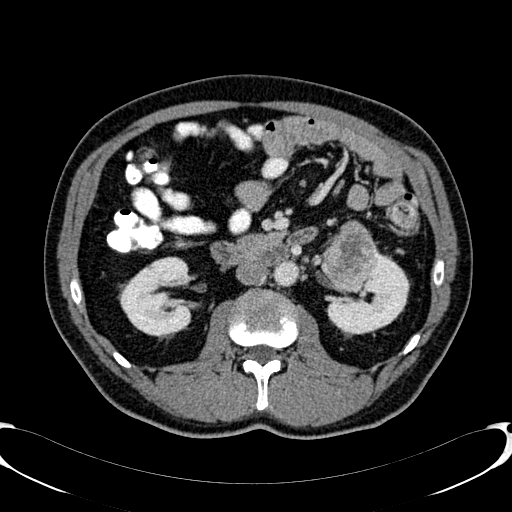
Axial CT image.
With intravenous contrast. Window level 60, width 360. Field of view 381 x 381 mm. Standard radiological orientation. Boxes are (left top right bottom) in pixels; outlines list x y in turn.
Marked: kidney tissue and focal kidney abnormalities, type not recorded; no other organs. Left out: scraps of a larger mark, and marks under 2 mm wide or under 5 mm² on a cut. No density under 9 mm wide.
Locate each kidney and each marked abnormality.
Right kidney tissue: outline (164 258 178 258 182 260 187 267 187 274 182 281 170 281 159 286 156 290 166 298 165 308 168 312 171 313 176 310 180 305 185 305 188 307 191 318 189 324 183 330 168 336 156 336 143 332 136 328 129 321 123 309 122 303 120 303 120 294 121 298 122 293 127 285 145 267); the slice crosses its middle third. Left kidney tissue: outline (377 253 392 259 406 274 409 283 409 293 405 307 390 323 377 330 368 333 353 333 346 331 335 325 329 319 328 306 333 301 343 301 345 303 356 303 359 301 365 301 369 304 371 302 370 297 373 295 373 293 366 289 363 289 363 285 373 269), at the level of its middle third.
- The left kidney has a lesion of 53 mm, anteromedial part, outline (349 222 361 223 367 229 374 243 377 253 377 258 369 278 364 284 362 290 357 293 335 287 326 276 323 265 325 250 329 247 334 235 340 230 342 225); attenuation near 80 HU, darker than the nearby kidney tissue (about 155 HU).
No lesion is recorded in the right kidney on this cut.